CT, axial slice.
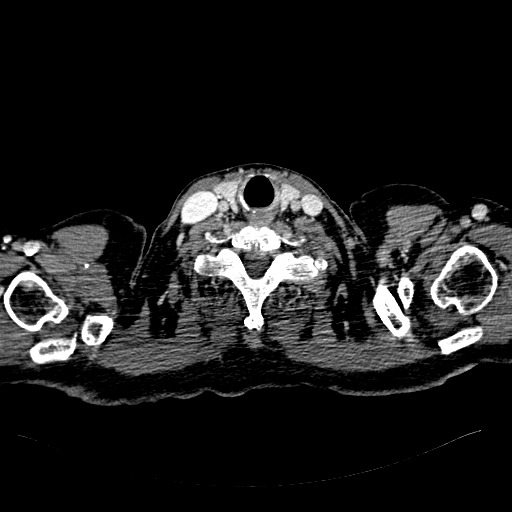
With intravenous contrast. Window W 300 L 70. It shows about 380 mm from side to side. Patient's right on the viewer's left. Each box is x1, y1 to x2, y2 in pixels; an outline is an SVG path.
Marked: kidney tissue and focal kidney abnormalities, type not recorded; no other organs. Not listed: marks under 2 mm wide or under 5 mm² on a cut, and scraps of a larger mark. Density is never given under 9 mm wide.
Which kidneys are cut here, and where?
The slice lies above the level of the kidneys, by about 28 cm; no kidney tissue is cut.
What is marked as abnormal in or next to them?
None.